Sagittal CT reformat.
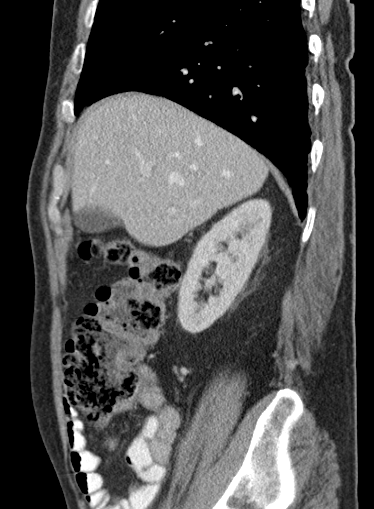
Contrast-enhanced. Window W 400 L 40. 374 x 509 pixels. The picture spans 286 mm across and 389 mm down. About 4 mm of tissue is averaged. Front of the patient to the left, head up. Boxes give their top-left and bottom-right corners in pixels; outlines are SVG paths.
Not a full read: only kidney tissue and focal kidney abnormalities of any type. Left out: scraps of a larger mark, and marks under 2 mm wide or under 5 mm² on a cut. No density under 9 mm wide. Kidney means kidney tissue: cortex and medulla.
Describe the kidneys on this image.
The right renal parenchyma is at x1=176 y1=197 x2=274 y2=336.
No focal abnormality is marked in the right kidney on this image.